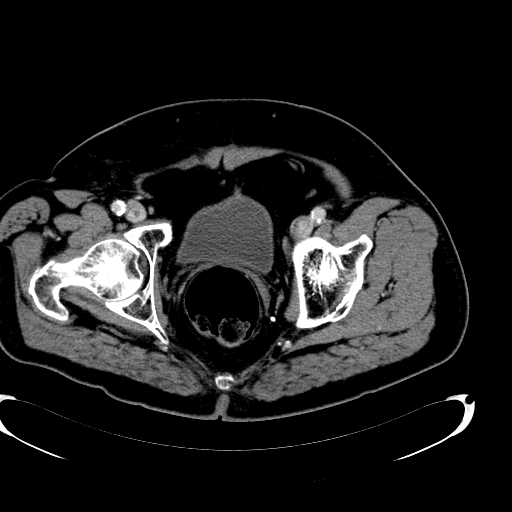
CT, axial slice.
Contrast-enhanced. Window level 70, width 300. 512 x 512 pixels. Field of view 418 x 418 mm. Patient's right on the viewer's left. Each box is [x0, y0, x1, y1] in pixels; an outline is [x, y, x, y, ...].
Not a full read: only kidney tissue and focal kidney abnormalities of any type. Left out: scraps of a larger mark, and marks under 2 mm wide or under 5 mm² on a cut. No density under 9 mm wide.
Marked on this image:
No kidney is on this slice, which lies roughly 14 cm below the level of the kidneys.